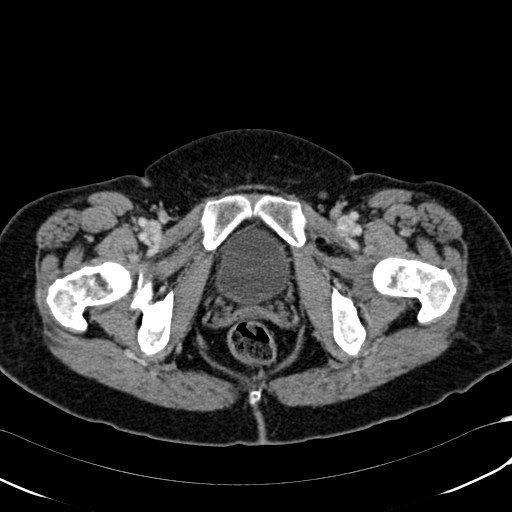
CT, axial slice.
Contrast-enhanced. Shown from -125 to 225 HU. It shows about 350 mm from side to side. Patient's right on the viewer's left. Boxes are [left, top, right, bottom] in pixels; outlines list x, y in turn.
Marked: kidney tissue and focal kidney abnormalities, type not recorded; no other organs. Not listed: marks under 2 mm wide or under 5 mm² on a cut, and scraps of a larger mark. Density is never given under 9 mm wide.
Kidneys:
No kidney is on this slice, which lies roughly 17 cm below the level of the kidneys.